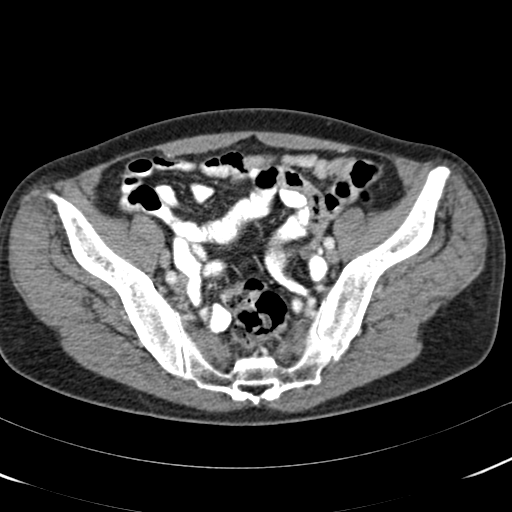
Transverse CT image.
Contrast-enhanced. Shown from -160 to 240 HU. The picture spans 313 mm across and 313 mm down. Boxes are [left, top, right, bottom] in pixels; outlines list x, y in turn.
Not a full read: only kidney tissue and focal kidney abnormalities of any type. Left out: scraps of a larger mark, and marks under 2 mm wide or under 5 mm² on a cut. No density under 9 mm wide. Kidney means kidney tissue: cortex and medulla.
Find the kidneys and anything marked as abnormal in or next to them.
The slice lies below the level of the kidneys, by about 11 cm; no kidney tissue is cut.